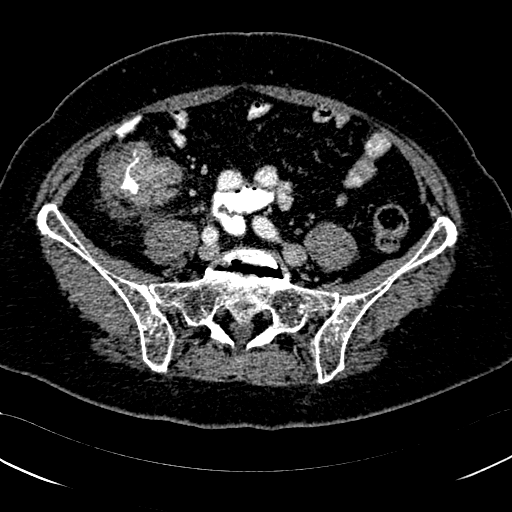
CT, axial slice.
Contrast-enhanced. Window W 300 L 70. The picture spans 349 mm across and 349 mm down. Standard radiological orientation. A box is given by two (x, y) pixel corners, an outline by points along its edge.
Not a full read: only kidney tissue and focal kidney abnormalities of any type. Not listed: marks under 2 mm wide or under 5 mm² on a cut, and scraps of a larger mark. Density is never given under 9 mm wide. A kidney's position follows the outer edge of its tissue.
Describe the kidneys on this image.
This slice is roughly 5 cm below the level of the kidneys and shows no kidney.